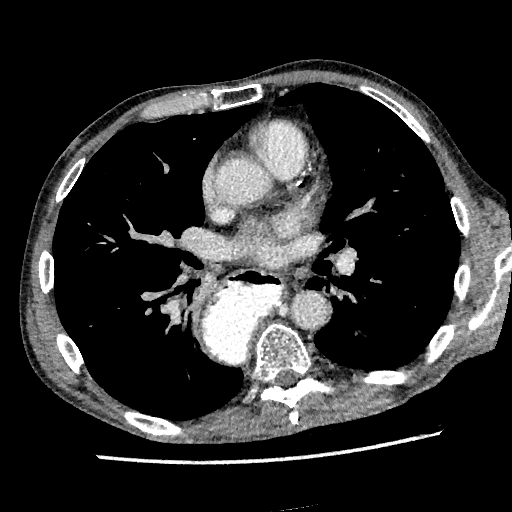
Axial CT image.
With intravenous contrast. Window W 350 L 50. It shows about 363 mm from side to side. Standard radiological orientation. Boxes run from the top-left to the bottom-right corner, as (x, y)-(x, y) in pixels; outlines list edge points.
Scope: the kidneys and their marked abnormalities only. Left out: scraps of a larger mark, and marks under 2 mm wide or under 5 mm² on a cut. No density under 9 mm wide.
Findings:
No kidney is on this slice, which lies about 9 cm above the level of the kidneys.